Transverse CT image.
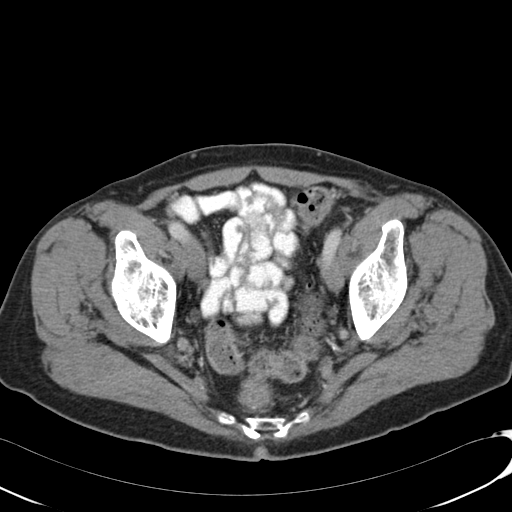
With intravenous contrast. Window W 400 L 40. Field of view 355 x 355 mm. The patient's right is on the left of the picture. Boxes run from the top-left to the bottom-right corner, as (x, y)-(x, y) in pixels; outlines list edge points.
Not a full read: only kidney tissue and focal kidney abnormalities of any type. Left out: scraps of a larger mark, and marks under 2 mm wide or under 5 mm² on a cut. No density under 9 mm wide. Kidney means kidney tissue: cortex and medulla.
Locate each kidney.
No kidney is on this slice, which lies about 13 cm below the level of the kidneys.
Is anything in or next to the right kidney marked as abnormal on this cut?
No.
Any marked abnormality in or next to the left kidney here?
No.